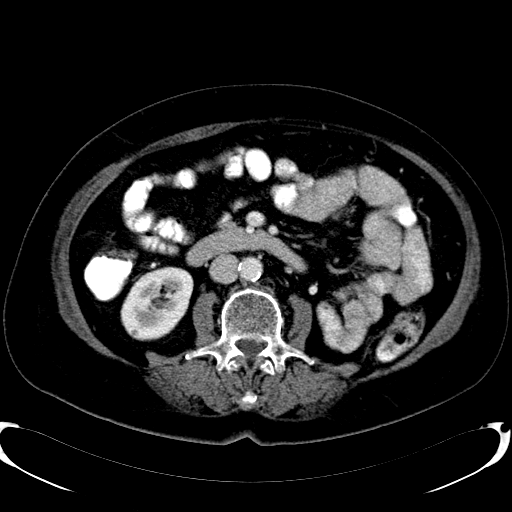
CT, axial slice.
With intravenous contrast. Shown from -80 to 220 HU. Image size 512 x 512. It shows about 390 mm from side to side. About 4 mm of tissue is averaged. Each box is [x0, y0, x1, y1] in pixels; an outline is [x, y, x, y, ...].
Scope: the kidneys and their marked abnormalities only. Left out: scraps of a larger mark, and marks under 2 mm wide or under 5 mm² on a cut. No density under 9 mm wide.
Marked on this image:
Right kidney tissue: outline [164, 268, 179, 268, 188, 272, 192, 277, 193, 289, 192, 294, 190, 295, 188, 307, 186, 308, 184, 315, 181, 317, 175, 328, 167, 335, 159, 337, 158, 339, 135, 339, 134, 335, 137, 333, 137, 331, 135, 329, 132, 331, 131, 334, 123, 326, 121, 313, 123, 303, 126, 301, 127, 295, 129, 294, 131, 288, 140, 277, 142, 277, 144, 274], at the level of its lower pole. The left kidney is absent.
- Focal abnormality of the right kidney, at [131, 328, 138, 336]; under 5 mm on this cut.